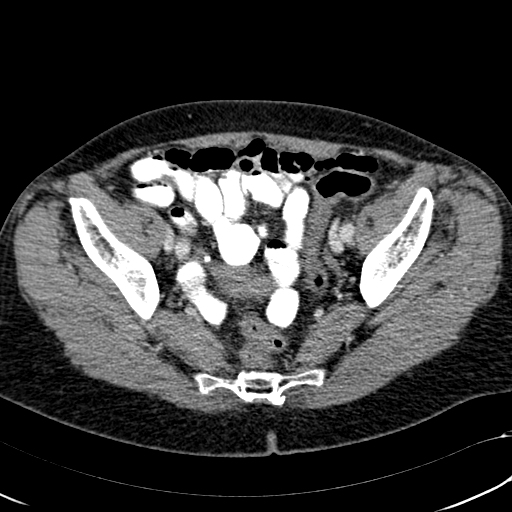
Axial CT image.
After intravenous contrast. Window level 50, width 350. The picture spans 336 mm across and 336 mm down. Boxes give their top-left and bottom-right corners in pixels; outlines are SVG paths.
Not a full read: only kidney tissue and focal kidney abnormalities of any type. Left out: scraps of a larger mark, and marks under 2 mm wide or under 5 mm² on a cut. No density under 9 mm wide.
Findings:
The slice lies below the level of the kidneys, by about 11 cm; no kidney tissue is cut.